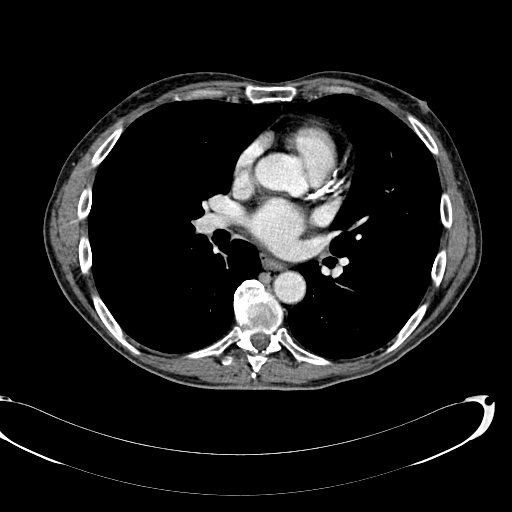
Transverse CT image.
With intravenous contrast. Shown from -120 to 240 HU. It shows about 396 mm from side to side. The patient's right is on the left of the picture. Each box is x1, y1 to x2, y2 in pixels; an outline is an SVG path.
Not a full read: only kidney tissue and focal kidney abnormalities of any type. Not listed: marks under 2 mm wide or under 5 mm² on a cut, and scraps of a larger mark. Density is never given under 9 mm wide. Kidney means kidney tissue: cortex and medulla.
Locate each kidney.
The slice lies above the level of the kidney, by roughly 11 cm; no kidney tissue is cut.
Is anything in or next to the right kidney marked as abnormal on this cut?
No.
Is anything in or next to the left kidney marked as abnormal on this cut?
No.